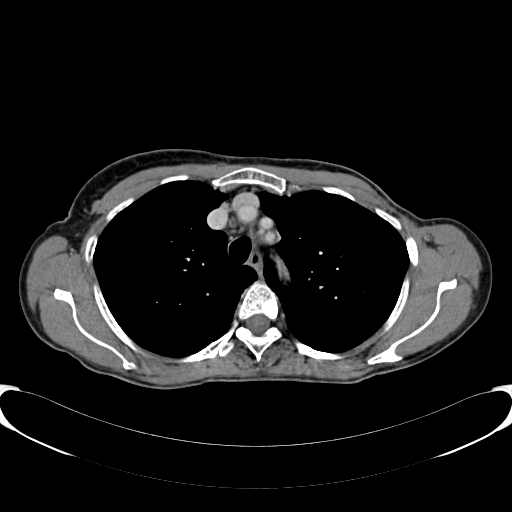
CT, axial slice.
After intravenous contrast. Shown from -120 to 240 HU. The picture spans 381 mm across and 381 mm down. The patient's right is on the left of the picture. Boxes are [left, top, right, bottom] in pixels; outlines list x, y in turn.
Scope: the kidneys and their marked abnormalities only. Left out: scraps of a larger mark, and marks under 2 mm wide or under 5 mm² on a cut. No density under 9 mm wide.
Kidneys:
The slice lies above the level of the kidneys, by about 18 cm; no kidney tissue is cut.